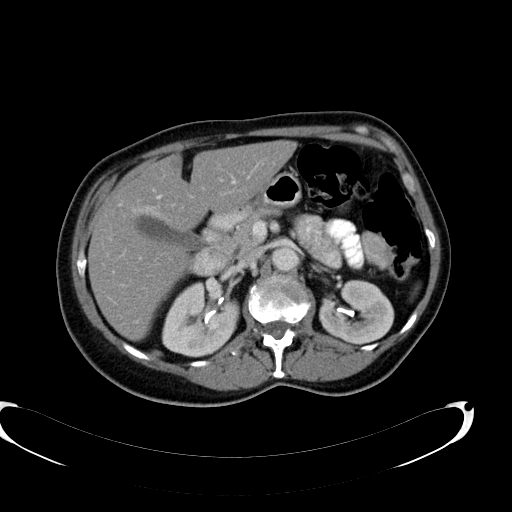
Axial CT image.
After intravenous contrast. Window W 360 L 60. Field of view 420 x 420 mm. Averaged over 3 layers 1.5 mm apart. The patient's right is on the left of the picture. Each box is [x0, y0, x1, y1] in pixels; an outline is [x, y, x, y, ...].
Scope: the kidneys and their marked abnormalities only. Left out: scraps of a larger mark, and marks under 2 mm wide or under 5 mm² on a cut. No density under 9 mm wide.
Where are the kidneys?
Right kidney [162, 282, 239, 358]; the slice crosses its middle third. Left kidney tissue: [317, 278, 396, 347].
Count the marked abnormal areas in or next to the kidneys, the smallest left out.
None.
No focal lesion is recorded in either kidney on this cut.